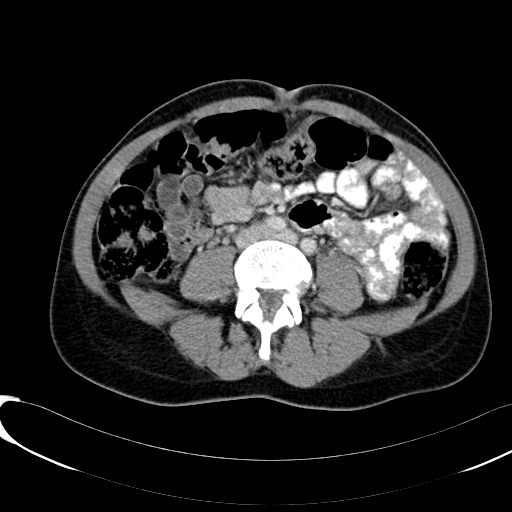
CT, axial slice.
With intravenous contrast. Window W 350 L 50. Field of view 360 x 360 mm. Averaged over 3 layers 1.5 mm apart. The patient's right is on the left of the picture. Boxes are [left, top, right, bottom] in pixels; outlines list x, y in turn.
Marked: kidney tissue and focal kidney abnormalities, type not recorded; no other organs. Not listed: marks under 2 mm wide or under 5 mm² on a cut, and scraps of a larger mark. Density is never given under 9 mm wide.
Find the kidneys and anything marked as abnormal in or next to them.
The slice lies below the level of the kidneys, by less than 3 cm; no kidney tissue is cut.